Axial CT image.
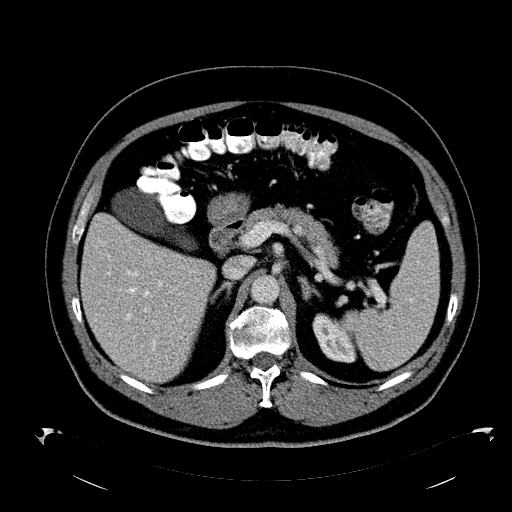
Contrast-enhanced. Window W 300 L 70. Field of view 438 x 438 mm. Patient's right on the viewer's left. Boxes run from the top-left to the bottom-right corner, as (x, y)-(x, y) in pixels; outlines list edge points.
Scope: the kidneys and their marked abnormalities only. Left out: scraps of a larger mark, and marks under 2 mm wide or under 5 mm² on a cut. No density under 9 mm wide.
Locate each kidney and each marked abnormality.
The right kidney is not seen on this cut. The left renal parenchyma is at (311, 312)-(357, 364), at the level of its upper pole.
No focal abnormality is marked in the left kidney on this image.